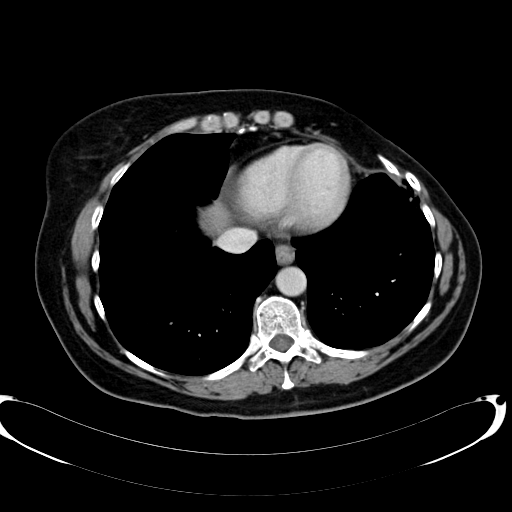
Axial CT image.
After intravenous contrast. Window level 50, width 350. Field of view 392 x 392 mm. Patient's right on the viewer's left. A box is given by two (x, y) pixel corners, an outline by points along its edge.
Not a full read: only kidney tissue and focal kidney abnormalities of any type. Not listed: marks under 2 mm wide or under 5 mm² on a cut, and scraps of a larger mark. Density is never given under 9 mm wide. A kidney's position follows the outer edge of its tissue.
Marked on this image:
The slice lies above the level of the kidneys, by roughly 5 cm; no kidney tissue is cut.